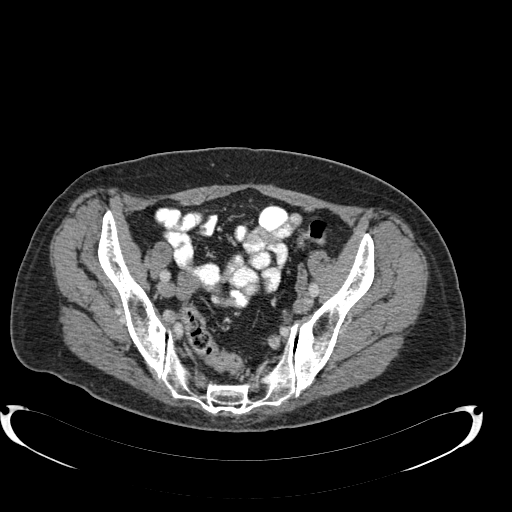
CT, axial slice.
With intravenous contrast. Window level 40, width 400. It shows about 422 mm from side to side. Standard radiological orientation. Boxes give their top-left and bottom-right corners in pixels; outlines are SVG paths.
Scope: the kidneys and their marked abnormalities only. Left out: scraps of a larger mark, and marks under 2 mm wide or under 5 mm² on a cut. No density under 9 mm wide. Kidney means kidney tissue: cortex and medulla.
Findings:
No kidney is on this slice, which lies about 11 cm below the level of the kidneys.